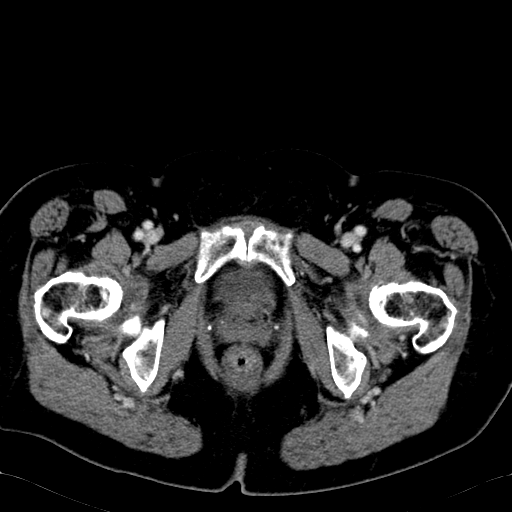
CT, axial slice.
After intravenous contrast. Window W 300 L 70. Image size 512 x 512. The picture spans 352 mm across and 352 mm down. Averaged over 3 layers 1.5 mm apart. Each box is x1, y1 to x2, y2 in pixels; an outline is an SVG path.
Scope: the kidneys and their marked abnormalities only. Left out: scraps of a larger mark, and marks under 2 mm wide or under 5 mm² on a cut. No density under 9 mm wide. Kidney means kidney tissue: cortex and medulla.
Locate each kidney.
No kidney is on this slice, which lies roughly 18 cm below the level of the kidney.
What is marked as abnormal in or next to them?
None.